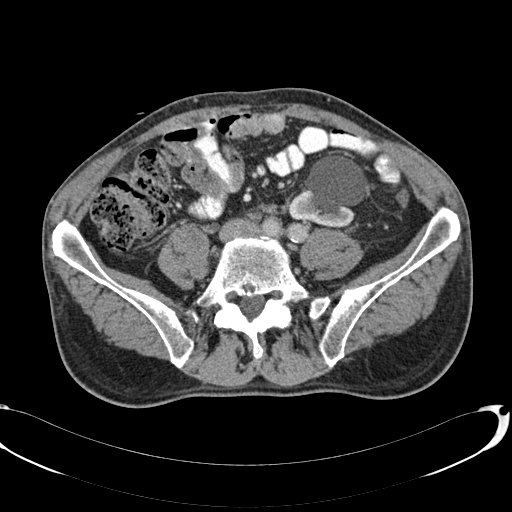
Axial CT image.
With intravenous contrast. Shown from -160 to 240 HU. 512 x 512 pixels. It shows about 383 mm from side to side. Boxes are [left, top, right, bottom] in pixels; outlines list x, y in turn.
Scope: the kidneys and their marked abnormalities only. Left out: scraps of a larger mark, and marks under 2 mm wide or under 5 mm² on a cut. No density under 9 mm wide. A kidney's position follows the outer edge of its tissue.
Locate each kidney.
No right kidney on this image. Left kidney tissue: [289, 189, 355, 229], at the level of its lower pole.
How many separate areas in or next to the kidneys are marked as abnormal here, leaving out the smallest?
None.
No focal abnormality is marked in the left kidney on this image.